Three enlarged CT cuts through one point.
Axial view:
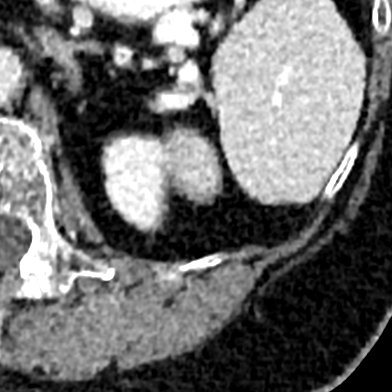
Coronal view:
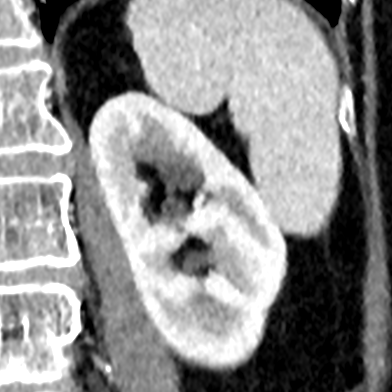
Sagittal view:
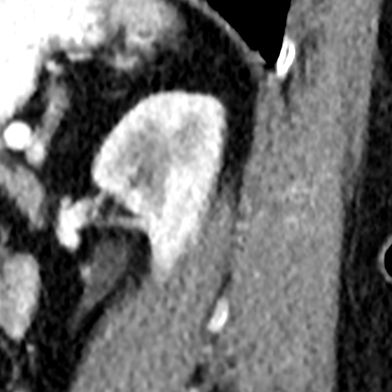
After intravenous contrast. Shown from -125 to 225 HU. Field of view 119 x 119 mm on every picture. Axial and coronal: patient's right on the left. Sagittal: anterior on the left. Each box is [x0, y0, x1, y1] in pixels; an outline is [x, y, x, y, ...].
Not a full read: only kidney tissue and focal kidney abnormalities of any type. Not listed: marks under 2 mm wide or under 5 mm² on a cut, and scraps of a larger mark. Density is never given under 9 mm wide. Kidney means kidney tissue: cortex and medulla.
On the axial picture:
Left kidney [102, 131, 168, 234], cut through its upper pole.
No lesion is recorded in the left kidney on this cut.
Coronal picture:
Left kidney [86, 87, 290, 370].
The left kidney shows no marked lesion here.
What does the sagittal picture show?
The left renal parenchyma is at [90, 87, 226, 263].
No focal abnormality is marked in the left kidney on this image.